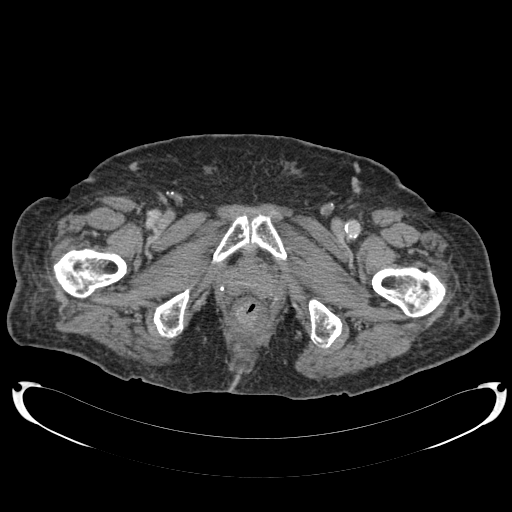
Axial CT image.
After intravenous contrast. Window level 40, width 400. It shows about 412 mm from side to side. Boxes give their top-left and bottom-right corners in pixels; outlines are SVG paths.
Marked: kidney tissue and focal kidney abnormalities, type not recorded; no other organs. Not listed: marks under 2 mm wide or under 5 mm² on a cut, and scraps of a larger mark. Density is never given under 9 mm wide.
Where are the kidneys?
No kidney is on this slice, which lies roughly 19 cm below the level of the kidneys.
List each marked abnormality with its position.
None.